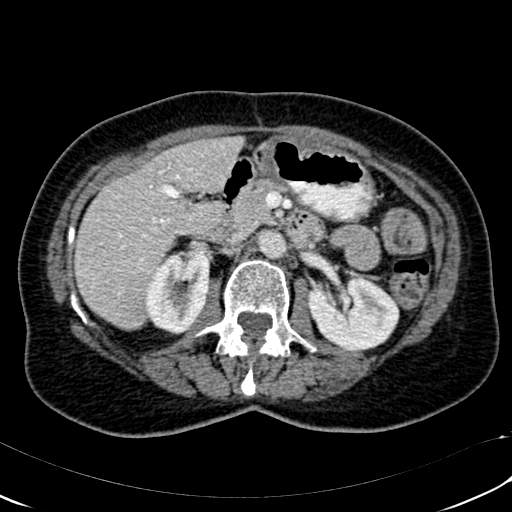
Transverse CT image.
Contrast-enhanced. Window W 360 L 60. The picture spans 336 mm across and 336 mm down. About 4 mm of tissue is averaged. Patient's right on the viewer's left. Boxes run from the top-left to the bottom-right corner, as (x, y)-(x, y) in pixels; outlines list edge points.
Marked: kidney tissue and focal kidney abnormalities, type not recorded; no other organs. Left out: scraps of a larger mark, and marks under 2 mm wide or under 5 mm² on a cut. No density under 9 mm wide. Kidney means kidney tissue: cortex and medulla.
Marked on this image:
Right kidney (143, 247)-(211, 336). The left renal parenchyma is at (308, 277)-(401, 353); the slice crosses its mid portion.
No focal abnormality is recorded in either kidney on this cut.